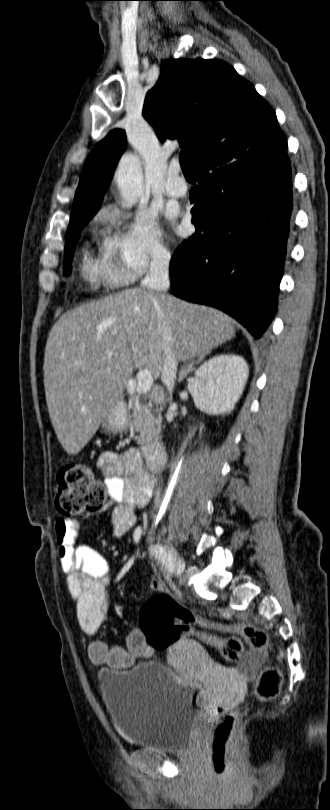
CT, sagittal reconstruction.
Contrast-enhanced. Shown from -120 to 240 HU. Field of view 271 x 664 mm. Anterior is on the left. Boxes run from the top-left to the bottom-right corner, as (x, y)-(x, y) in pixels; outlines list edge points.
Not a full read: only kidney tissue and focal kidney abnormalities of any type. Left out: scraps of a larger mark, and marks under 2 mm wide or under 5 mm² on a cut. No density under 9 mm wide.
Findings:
Right kidney tissue: (186, 353)-(250, 417).
No focal abnormality is marked in the right kidney on this image.